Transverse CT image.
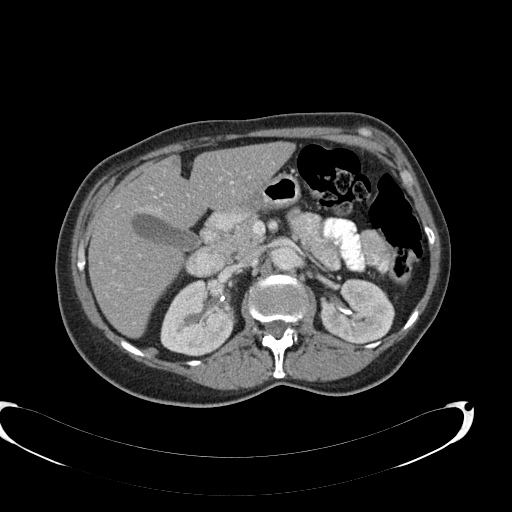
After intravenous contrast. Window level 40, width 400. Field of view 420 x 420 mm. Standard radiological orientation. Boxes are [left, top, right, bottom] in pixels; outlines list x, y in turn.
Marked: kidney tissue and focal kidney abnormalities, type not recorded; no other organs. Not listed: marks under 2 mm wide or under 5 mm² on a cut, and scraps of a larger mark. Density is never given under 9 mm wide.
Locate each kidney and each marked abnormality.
Right kidney tissue: outline [199, 281, 203, 282, 205, 285, 206, 299, 200, 311, 196, 313, 190, 320, 197, 326, 202, 324, 211, 314, 223, 312, 231, 313, 233, 319, 233, 329, 228, 338, 216, 349, 206, 354, 192, 356, 191, 354, 178, 353, 167, 348, 161, 342, 161, 329, 163, 328, 164, 319, 169, 307, 175, 297, 187, 286], at the level of its interpolar region. Left kidney tissue: outline [354, 279, 364, 280, 365, 282, 377, 285, 388, 296, 394, 308, 394, 321, 391, 325, 389, 332, 382, 338, 370, 341, 366, 344, 350, 343, 349, 341, 346, 341, 339, 338, 338, 336, 329, 333, 325, 329, 321, 319, 323, 309, 322, 304, 331, 304, 332, 313, 336, 313, 334, 315, 336, 316, 348, 322, 363, 323, 366, 320, 366, 319, 362, 315, 359, 315, 356, 312, 354, 312, 358, 310, 354, 307, 352, 307, 341, 294, 341, 289, 347, 280]; the slice crosses its interpolar region.
No focal abnormality is marked in either kidney on this image.